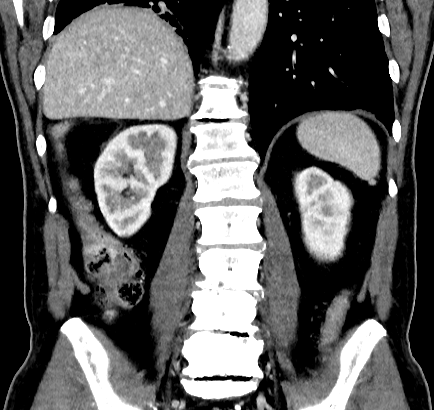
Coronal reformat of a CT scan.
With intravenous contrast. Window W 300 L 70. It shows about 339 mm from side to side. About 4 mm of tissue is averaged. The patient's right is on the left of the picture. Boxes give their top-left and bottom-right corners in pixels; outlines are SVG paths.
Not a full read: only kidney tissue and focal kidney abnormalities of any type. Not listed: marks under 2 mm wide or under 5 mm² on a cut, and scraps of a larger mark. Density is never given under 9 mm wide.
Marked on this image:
Right kidney tissue: outline M145 124H165L170 127L177 136V152L174 159V168L172 171V175L166 183L157 190L154 200L151 204V212L148 217L133 234L125 237L118 235L112 229L100 209L97 199V192L94 186V166L99 159L104 147L123 129L135 125Z. Left kidney tissue: outline M311 167L323 169L337 180L342 182L351 191L353 197V208L350 213V221L348 224L349 234L344 242V253L339 259L335 261H323L309 253L301 234V213L298 210V205L294 198L292 180L296 173Z.
No focal abnormality is marked in either kidney on this image.